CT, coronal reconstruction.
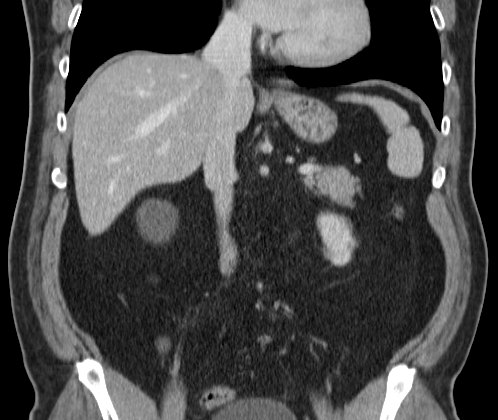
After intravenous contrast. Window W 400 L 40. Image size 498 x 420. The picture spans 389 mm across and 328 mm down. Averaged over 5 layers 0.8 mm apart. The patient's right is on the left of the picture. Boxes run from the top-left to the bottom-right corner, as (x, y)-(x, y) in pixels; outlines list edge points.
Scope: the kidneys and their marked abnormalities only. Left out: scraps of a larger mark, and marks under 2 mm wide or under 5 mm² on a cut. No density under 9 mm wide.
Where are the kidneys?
On the right, this cut meets only the focal lesion; it joins the kidney tissue on other slices. Left kidney tissue: outline (332, 214) (343, 219) (349, 225) (353, 235) (354, 248) (352, 257) (350, 261) (344, 266) (335, 266) (328, 258) (326, 254) (324, 241) (318, 226) (320, 217) (329, 216).
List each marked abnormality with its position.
36 by 33 mm focal lesion of the right kidney, outline (150, 199) (160, 199) (169, 202) (176, 207) (179, 214) (179, 226) (169, 240) (162, 244) (154, 244) (150, 242) (143, 235) (138, 226) (137, 213) (143, 202) (145, 200); average density 10 HU, near water density.
Left renal focal lesion, at (323, 214)-(330, 218); seen only at its margin on this cut.